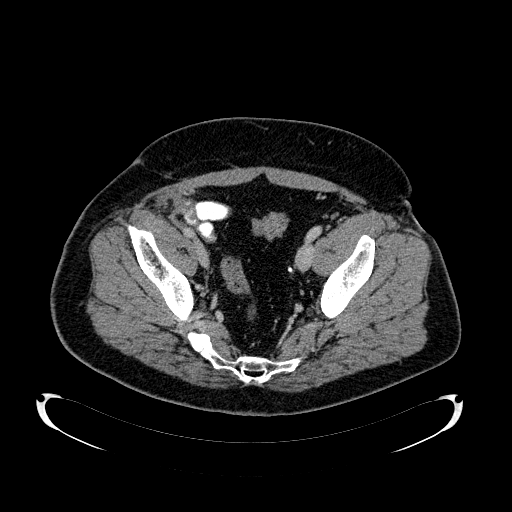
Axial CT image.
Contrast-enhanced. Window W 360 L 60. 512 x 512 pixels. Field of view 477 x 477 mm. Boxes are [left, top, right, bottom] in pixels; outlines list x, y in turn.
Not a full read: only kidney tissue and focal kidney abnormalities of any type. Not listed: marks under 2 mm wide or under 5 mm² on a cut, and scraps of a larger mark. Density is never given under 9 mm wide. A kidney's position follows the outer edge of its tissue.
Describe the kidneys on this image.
This slice is about 15 cm below the level of the kidneys and shows no kidney.